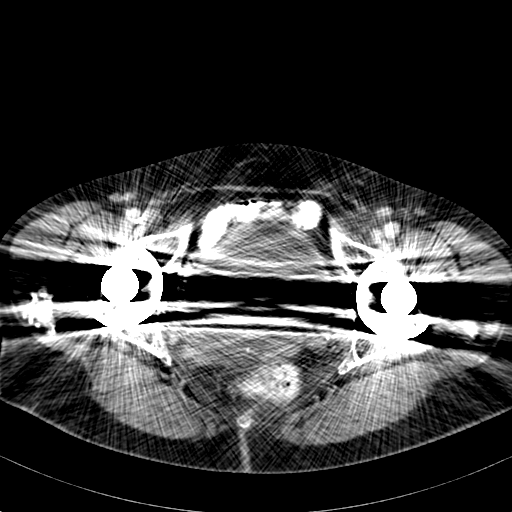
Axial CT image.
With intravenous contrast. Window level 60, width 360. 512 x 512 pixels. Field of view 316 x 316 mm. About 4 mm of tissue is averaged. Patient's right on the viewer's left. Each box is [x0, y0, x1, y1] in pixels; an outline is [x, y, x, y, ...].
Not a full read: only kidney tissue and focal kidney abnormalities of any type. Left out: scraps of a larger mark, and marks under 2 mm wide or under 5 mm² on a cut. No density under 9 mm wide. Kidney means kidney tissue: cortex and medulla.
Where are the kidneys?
The slice lies below the level of the kidneys, by roughly 17 cm; no kidney tissue is cut.
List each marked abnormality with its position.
None.